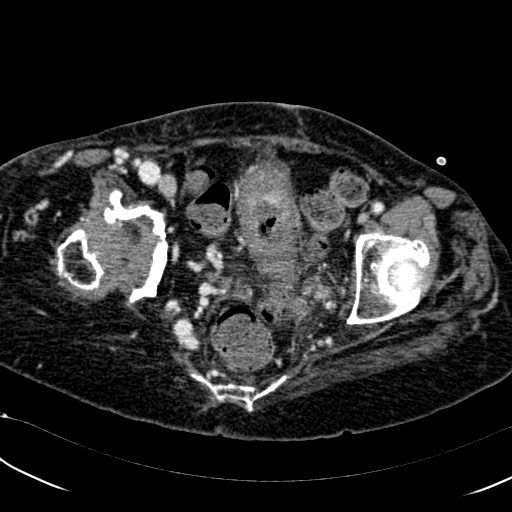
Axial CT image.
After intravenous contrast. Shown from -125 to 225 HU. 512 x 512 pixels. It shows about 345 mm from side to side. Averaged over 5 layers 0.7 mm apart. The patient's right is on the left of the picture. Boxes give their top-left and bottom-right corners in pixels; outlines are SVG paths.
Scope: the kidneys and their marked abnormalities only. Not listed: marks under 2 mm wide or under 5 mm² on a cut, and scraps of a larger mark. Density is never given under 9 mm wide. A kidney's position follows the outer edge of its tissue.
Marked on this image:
The slice lies below the level of the kidney, by about 16 cm; no kidney tissue is cut.